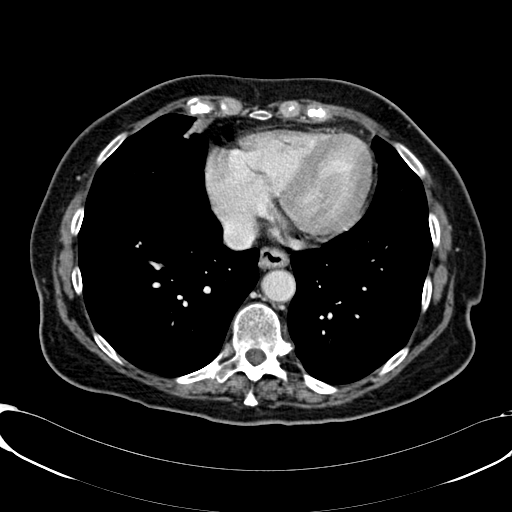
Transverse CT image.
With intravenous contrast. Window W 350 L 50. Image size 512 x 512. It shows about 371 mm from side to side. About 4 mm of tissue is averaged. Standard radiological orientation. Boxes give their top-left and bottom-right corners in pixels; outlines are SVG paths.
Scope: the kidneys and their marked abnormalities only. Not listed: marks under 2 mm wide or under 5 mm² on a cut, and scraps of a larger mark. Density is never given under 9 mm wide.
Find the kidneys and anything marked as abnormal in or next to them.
No kidney is on this slice, which lies roughly 5 cm above the level of the kidneys.